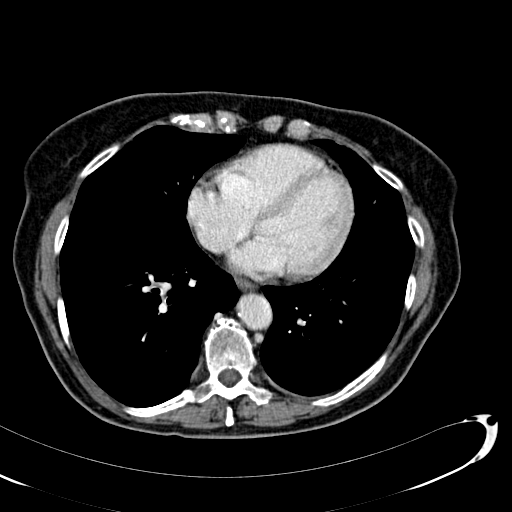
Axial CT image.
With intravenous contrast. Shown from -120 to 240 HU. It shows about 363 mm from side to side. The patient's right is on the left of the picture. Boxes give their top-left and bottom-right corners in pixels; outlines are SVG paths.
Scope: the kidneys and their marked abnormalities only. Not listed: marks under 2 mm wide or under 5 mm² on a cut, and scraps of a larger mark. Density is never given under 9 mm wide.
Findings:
No kidney is on this slice, which lies about 9 cm above the level of the kidneys.